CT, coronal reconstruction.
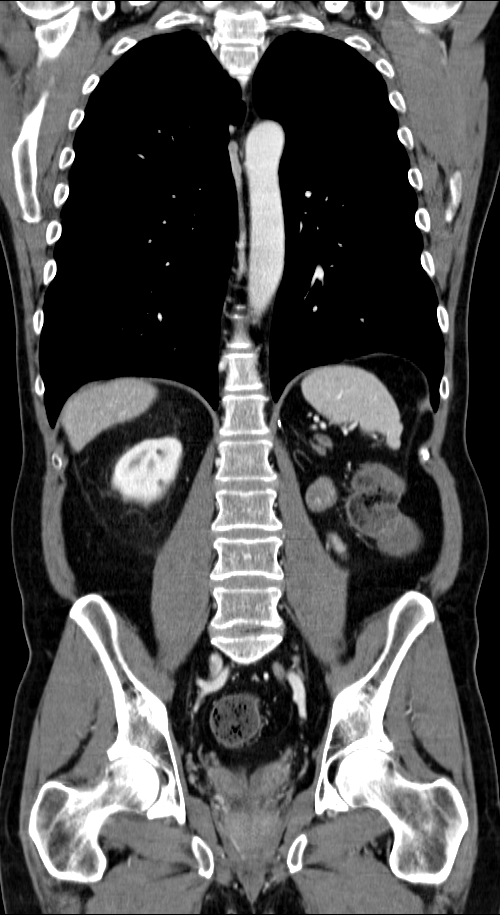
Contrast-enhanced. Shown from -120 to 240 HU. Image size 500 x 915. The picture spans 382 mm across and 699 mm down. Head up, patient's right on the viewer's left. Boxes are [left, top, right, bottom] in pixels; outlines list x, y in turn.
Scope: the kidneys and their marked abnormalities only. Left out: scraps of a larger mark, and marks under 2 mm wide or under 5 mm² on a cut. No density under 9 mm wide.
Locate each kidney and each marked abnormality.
Right kidney tissue: outline [146, 438, 175, 438, 181, 443, 182, 446, 182, 455, 179, 461, 178, 469, 174, 480, 164, 491, 160, 498, 150, 504, 145, 504, 142, 501, 132, 501, 127, 499, 122, 493, 114, 487, 112, 483, 115, 466, 119, 459, 132, 446, 139, 442, 142, 442]. The left kidney is not seen on this cut.
| Finding and side | Description | Size on this cut | Attenuation | Position |
|---|---|---|---|---|
| focal abnormality, right kidney | smaller than 5 mm in this plane | - | - | [155, 447, 163, 455] |
| focal abnormality, right kidney | smaller than 5 mm in this plane | - | - | [157, 478, 164, 486] |